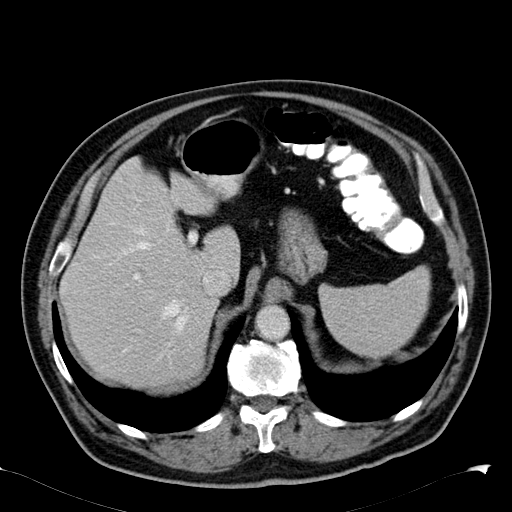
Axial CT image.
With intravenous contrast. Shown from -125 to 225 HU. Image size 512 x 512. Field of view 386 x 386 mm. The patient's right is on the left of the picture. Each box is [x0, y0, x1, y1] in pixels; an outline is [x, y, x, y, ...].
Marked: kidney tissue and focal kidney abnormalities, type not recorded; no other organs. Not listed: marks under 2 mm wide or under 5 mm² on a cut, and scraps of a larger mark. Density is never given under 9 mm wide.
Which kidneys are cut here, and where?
The slice lies above the level of the kidney, by roughly 4 cm; no kidney tissue is cut.
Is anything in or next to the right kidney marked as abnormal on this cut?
No.
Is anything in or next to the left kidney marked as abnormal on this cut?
No.